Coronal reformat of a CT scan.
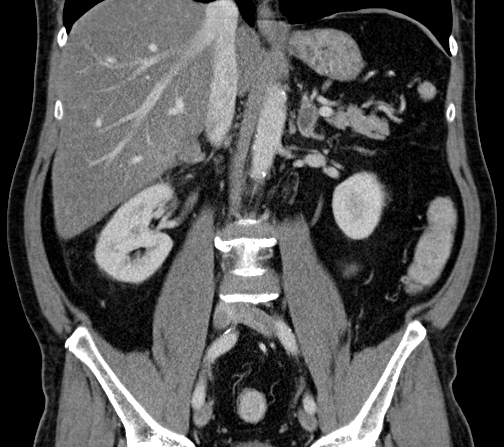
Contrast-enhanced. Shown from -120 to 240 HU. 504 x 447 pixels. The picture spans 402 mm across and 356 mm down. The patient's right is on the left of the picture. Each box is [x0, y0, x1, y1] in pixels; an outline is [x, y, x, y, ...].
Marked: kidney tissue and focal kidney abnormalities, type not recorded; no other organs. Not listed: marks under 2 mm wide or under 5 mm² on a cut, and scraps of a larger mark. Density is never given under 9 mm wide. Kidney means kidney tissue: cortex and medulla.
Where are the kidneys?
Right kidney [93, 182, 174, 285]. The left renal parenchyma is at [330, 171, 386, 242].
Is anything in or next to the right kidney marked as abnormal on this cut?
No. The right kidney shows no marked focal abnormality here.
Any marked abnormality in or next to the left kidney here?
No. The left kidney shows no marked focal abnormality here.